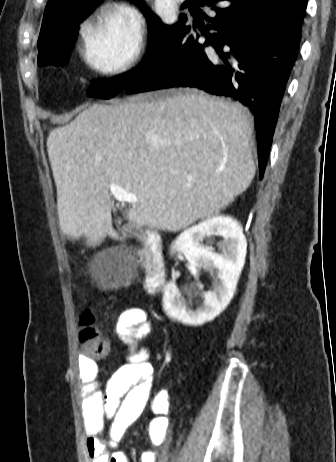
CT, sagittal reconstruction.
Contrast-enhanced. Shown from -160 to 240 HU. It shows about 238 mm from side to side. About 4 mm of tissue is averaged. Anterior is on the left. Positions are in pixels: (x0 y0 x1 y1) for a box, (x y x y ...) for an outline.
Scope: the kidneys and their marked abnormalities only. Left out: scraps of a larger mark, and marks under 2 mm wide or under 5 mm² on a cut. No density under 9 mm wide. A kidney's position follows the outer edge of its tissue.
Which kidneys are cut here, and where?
The right renal parenchyma is at (161 214 249 327).
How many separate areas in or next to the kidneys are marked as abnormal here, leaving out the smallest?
None to list on this cut.